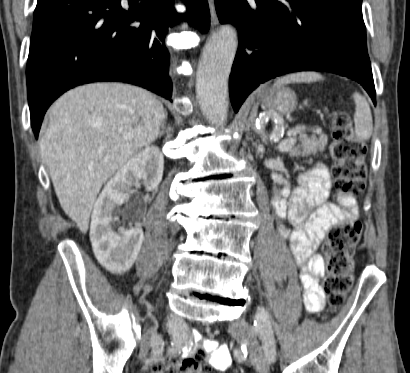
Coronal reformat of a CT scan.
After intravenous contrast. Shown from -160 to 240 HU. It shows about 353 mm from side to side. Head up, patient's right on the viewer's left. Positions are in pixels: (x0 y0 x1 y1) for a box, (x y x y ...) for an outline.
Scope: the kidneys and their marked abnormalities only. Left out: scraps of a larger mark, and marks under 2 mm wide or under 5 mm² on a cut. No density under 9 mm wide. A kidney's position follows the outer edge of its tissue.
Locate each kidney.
The right renal parenchyma is at (88 146 166 277). The left kidney is not seen on this cut.
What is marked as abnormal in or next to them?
None to list on this cut.